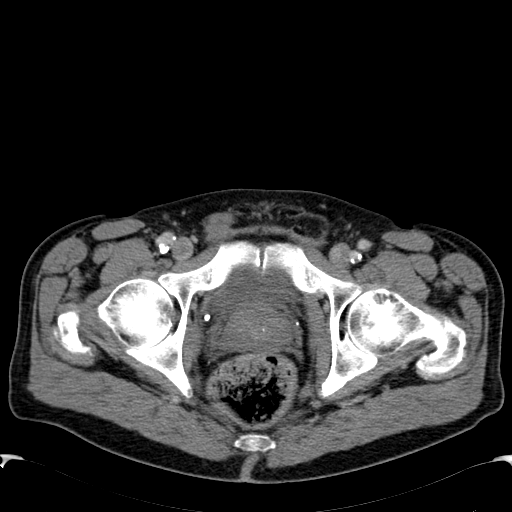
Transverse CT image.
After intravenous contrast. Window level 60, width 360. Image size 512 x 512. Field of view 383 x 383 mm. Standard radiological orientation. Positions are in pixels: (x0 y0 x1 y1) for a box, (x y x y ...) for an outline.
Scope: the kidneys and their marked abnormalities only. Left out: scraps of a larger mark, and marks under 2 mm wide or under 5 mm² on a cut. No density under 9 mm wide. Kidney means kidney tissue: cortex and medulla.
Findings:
This slice is about 18 cm below the level of the kidneys and shows no kidney.